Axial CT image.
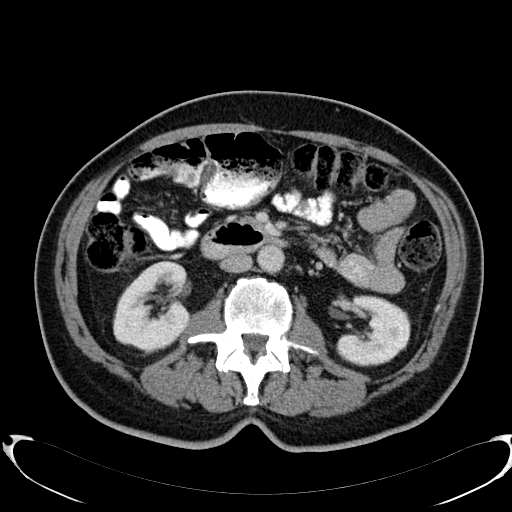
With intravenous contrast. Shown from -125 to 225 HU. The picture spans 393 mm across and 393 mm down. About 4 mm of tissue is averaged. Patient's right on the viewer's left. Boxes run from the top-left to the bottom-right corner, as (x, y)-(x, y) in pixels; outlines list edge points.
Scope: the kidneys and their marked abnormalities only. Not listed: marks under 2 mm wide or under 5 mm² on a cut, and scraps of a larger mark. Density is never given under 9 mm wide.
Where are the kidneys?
Right kidney (112, 259)-(190, 352), cut through its interpolar region. Left kidney (335, 294)-(412, 367), cut through its interpolar region.
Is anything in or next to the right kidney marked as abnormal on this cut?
No. No lesion is recorded in the right kidney on this cut.
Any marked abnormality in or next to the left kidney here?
No. The left kidney shows no marked lesion here.